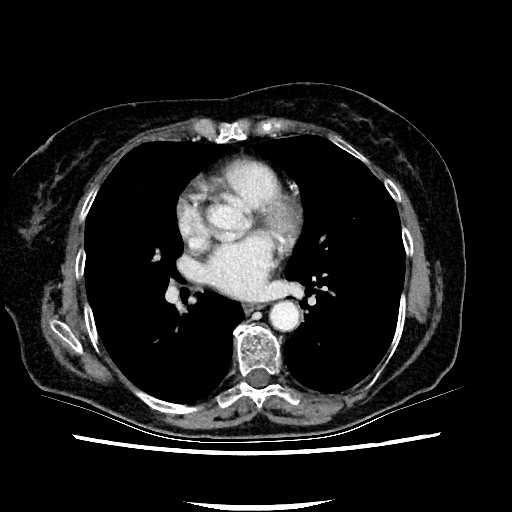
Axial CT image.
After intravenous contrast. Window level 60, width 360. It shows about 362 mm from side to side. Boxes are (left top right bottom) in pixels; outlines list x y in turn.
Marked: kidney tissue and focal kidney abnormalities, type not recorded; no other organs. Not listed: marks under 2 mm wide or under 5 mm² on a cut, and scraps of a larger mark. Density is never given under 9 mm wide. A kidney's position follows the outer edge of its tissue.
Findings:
No kidney is on this slice, which lies roughly 12 cm above the level of the kidneys.